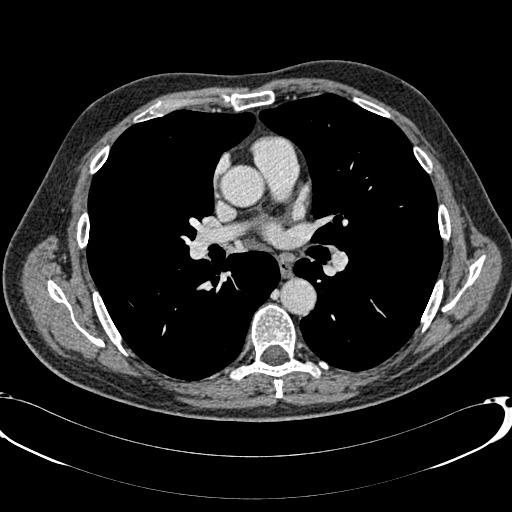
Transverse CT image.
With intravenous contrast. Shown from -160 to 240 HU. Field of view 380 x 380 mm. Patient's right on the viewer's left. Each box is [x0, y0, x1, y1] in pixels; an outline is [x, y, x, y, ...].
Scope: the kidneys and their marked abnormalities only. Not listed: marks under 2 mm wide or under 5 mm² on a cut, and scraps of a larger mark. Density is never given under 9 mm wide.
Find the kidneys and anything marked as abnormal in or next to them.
No kidney is on this slice, which lies about 12 cm above the level of the kidneys.